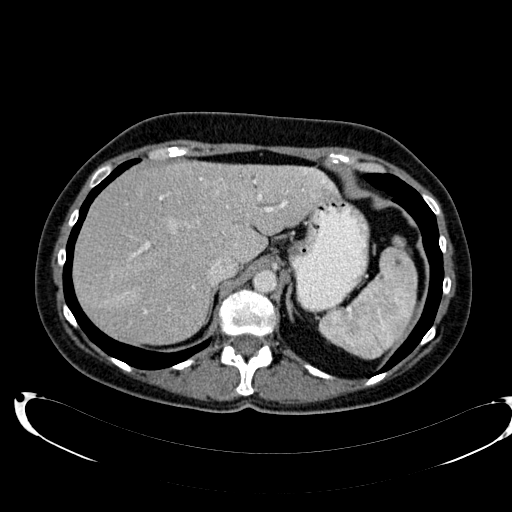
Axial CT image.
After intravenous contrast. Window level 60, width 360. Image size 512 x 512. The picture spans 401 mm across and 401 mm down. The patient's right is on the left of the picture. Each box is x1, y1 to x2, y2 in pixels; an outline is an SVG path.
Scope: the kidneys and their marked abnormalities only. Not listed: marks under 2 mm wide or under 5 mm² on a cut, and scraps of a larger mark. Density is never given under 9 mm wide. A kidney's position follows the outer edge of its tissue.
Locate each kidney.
This slice is less than 3 cm above the level of the kidneys and shows no kidney.
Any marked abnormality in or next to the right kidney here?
No.
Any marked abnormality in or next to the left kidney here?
No.